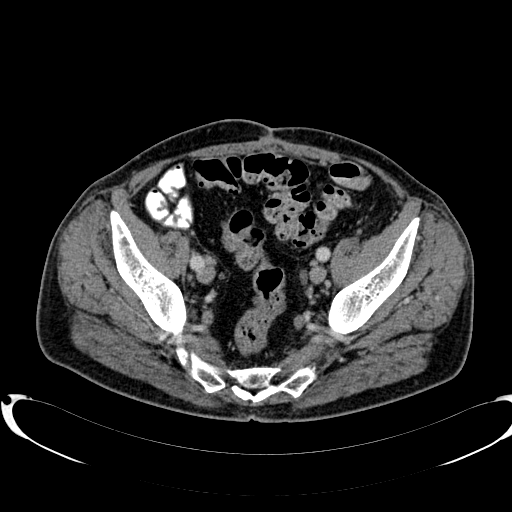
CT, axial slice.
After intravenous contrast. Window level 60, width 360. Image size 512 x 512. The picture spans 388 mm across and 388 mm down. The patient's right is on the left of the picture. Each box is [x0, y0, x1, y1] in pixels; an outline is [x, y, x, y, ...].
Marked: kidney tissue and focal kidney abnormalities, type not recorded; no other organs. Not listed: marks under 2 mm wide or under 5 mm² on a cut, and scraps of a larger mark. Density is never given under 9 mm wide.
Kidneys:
This slice is roughly 9 cm below the level of the kidneys and shows no kidney.